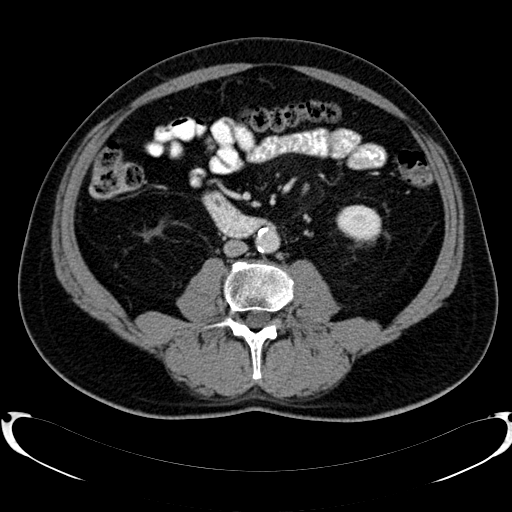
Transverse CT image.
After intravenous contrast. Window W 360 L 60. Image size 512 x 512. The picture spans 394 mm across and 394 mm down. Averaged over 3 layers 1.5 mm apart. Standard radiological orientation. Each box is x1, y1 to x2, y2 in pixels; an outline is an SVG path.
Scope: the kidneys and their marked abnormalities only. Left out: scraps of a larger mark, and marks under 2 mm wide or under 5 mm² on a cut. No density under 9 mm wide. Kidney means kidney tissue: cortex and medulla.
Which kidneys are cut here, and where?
No right kidney on this image. Left kidney tissue: outline M353 206L368 207L375 211L379 217L380 231L374 238L352 237L345 232L338 224L342 211Z, cut through its lower pole.
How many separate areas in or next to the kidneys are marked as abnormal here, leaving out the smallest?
None.
No focal abnormality is marked in the left kidney on this image.